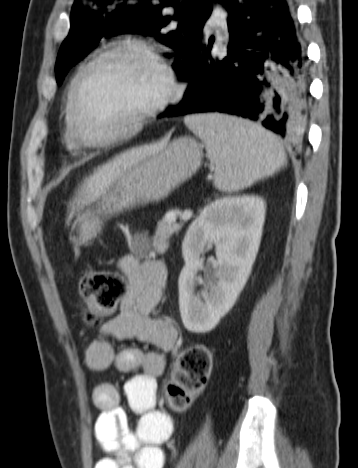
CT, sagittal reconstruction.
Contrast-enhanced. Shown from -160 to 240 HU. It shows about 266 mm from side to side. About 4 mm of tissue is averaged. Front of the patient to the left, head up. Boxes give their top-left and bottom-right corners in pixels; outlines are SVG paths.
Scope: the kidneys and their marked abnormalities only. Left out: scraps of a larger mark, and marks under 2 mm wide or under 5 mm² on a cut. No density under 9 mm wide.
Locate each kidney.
Left kidney x1=176 y1=193 x2=268 y2=335.
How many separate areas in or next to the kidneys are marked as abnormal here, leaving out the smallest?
None.
No focal abnormality is marked in the left kidney on this image.